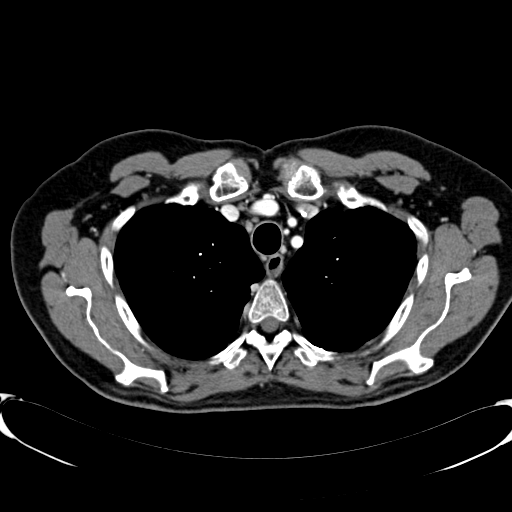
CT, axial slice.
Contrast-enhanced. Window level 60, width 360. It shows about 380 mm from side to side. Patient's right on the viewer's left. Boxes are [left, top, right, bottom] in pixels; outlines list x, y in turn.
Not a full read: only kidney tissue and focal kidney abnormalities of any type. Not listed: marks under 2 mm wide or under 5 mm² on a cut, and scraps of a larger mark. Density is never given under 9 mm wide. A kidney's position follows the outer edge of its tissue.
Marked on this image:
No kidney is on this slice, which lies roughly 26 cm above the level of the kidneys.